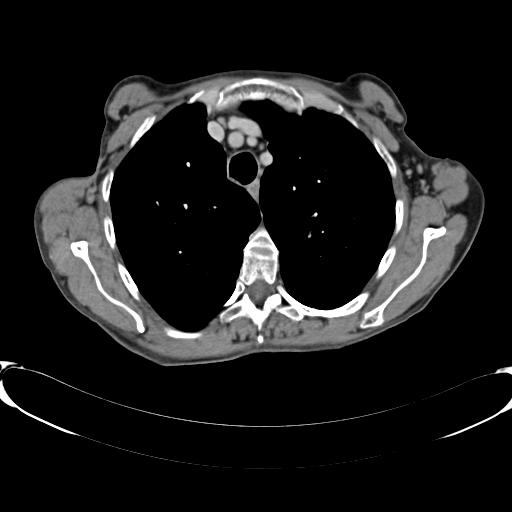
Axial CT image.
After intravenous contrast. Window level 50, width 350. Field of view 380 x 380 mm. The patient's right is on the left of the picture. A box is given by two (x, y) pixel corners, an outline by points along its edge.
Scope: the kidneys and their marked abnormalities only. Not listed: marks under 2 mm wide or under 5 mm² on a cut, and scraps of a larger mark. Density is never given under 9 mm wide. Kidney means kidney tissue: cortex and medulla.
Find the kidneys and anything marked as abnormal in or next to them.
This slice is about 18 cm above the level of the kidneys and shows no kidney.